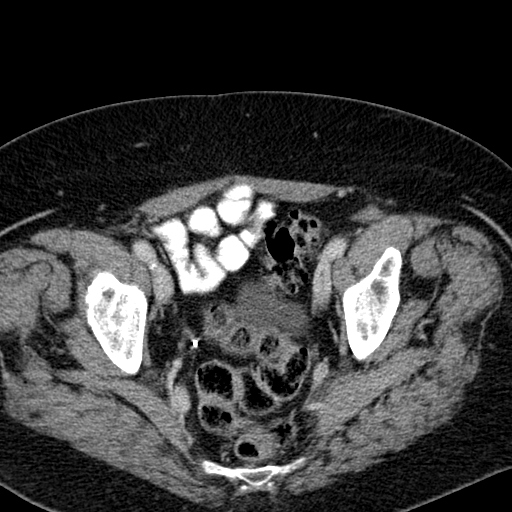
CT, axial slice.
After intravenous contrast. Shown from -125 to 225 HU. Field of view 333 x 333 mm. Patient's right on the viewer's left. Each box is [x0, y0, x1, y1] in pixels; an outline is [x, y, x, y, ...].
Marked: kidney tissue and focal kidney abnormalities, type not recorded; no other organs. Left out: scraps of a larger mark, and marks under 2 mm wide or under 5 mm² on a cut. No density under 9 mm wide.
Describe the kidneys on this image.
No kidney is on this slice, which lies about 12 cm below the level of the kidneys.